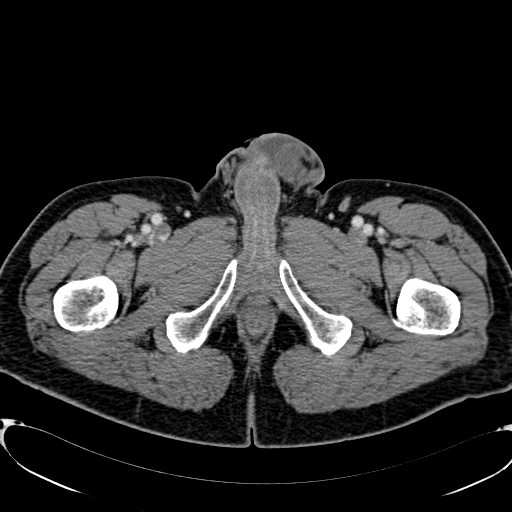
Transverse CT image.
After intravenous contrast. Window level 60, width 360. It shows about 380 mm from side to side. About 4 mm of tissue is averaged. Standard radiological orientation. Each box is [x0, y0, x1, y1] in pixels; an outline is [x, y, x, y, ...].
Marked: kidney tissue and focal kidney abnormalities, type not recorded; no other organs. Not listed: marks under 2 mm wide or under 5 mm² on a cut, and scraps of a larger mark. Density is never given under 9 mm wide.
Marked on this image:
The slice lies below the level of the kidney, by about 24 cm; no kidney tissue is cut.